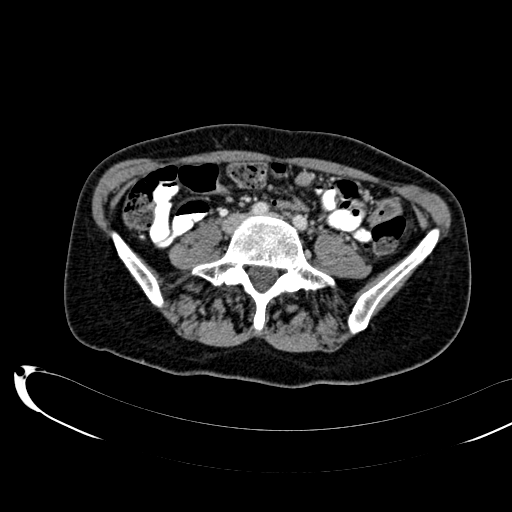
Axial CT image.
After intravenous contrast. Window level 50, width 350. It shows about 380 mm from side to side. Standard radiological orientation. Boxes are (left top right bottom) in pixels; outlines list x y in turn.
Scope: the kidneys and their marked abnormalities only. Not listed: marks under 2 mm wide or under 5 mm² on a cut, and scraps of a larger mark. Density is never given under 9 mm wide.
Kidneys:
This slice is about 5 cm below the level of the kidneys and shows no kidney.